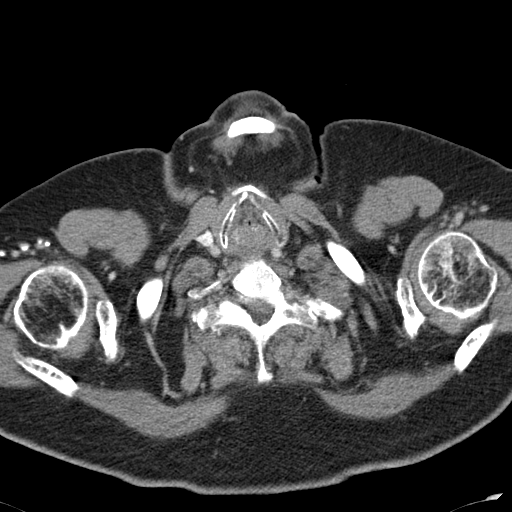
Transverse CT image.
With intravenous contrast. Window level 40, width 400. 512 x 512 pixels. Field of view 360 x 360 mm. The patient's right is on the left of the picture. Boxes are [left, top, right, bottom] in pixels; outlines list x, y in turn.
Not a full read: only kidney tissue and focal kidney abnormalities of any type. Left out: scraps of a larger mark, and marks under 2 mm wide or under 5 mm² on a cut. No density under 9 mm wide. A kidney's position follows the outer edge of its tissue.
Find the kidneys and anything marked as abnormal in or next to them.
The slice lies above the level of the kidneys, by roughly 29 cm; no kidney tissue is cut.